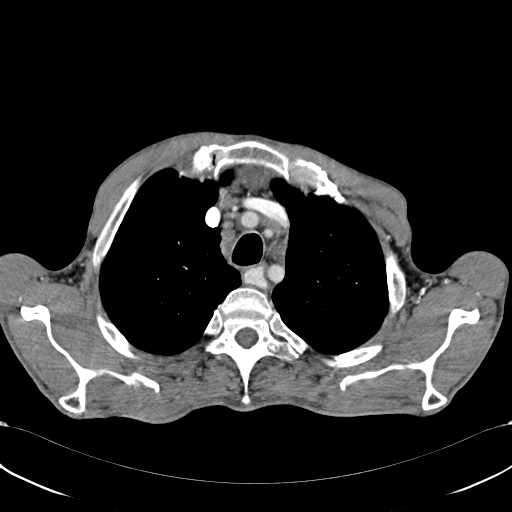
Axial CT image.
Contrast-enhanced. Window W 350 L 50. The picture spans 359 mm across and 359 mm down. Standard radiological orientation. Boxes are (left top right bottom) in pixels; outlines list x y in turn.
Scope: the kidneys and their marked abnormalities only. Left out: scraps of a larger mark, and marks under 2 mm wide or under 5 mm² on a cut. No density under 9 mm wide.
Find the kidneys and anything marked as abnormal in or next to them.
No kidney is on this slice, which lies about 27 cm above the level of the kidney.